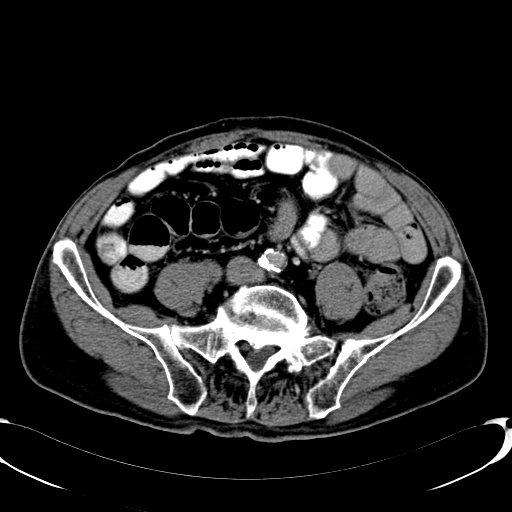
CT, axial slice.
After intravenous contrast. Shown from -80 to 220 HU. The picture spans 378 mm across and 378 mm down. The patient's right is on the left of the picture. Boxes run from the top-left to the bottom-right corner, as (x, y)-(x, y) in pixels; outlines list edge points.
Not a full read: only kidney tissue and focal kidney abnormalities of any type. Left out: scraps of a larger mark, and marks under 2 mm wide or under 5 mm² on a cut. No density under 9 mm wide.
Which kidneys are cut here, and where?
This slice is less than 3 cm below the level of the kidneys and shows no kidney.
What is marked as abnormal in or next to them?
None.